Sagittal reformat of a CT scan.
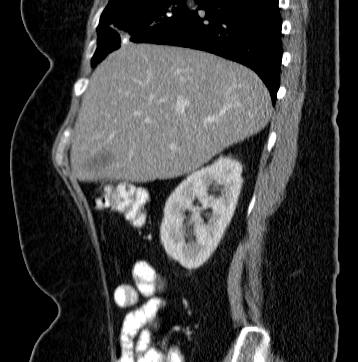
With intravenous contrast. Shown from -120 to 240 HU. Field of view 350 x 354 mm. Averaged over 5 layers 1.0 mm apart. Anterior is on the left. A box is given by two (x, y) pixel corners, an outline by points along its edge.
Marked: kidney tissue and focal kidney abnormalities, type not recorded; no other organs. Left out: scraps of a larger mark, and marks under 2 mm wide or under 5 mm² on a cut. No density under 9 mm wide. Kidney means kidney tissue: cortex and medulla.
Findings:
Right kidney tissue: (159, 156)-(244, 271).
No focal abnormality is marked in the right kidney on this image.